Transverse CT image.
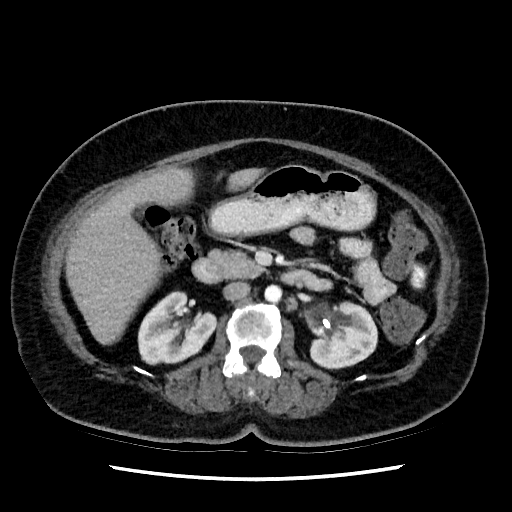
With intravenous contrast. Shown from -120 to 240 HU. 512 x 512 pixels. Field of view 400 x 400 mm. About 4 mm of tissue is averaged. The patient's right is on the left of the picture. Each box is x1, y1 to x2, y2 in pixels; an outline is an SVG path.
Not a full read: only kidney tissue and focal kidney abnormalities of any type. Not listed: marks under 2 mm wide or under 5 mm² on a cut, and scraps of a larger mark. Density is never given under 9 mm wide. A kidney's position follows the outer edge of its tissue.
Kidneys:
The right renal parenchyma is at x1=136 y1=290 x2=218 y2=367, cut through its mid portion. Left kidney tissue: x1=309 y1=300 x2=380 y2=371; the slice crosses its mid portion.
No focal abnormality is recorded in either kidney on this cut.